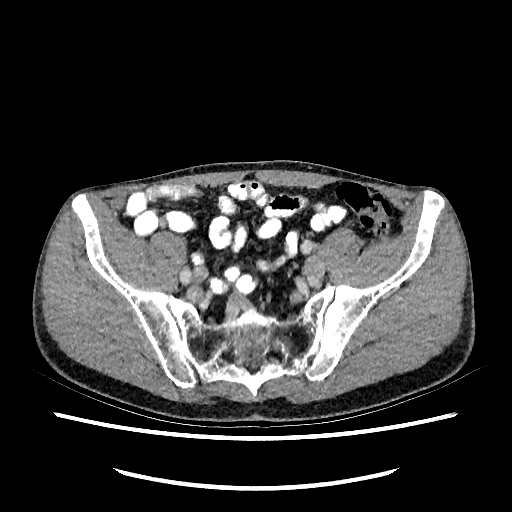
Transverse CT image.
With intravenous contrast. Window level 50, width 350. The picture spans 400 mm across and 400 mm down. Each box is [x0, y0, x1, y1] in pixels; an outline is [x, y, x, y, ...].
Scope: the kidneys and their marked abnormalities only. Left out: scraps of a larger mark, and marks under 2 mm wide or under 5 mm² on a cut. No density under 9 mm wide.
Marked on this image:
No kidney is on this slice, which lies roughly 11 cm below the level of the kidneys.